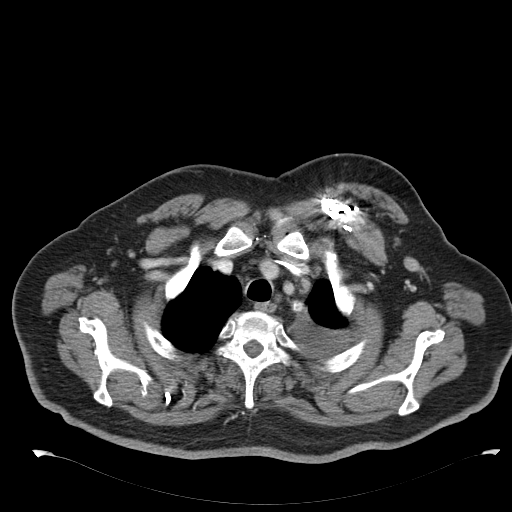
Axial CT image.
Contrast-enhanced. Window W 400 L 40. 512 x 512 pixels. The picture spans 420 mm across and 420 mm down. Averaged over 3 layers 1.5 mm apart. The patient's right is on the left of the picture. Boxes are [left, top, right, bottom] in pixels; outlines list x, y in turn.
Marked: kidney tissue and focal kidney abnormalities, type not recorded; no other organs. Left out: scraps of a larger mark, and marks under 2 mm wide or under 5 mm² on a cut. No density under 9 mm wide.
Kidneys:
The slice lies above the level of the kidneys, by roughly 24 cm; no kidney tissue is cut.